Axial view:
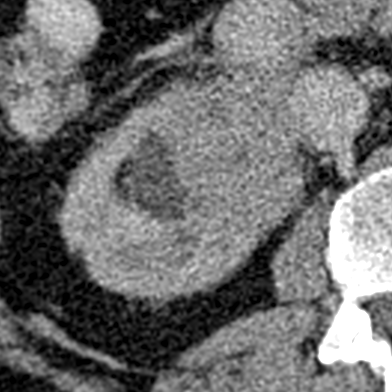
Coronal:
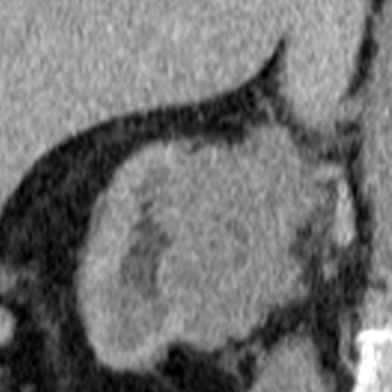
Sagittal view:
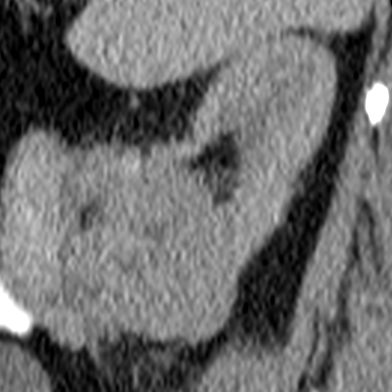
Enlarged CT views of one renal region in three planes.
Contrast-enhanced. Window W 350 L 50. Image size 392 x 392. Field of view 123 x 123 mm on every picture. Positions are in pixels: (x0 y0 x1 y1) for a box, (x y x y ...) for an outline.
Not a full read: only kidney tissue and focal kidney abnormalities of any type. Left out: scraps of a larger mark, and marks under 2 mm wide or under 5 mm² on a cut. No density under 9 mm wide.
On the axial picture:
Right kidney tissue: in two parts, outline (185 77 194 80 213 80 214 86 197 93 190 103 189 125 184 130 180 141 178 176 174 177 166 169 165 153 155 143 147 143 141 149 138 149 121 169 121 175 118 178 118 189 134 205 165 215 169 225 182 238 188 238 204 225 204 210 192 198 194 193 210 197 230 220 246 223 251 226 265 226 276 221 281 221 282 224 275 232 262 236 240 261 240 264 221 283 215 283 209 289 194 289 191 292 182 292 176 301 134 301 131 298 125 297 132 293 128 289 107 286 101 280 98 280 85 267 85 261 74 253 73 246 68 241 65 241 64 231 61 226 61 215 64 210 64 191 65 188 73 183 85 159 113 131 116 131 134 113 137 113 166 87) and (224 77 297 132), cut through its interpolar region.
[{"finding": "focal lesion", "kidney": "right", "site": "anteromedial part", "size": "48 mm", "density": "about 65 HU inside, similar to the adjacent parenchyma (60 HU)", "location": "outline (211 86 231 87 236 92 252 99 263 110 267 111 278 125 293 129 283 135 290 137 295 143 299 145 293 146 286 150 299 159 299 164 297 165 297 177 299 181 297 183 297 195 299 199 288 210 288 213 275 223 266 226 250 226 245 223 229 220 209 197 186 191 181 184 178 175 180 140 184 129 189 124 189 105 196 93)"}]
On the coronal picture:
Right kidney tissue: in two parts, outline (172 139 188 142 194 153 209 155 215 161 210 172 198 177 200 179 199 183 190 186 197 191 198 196 190 201 192 206 182 210 188 214 183 222 178 224 180 226 189 227 192 233 190 236 182 239 185 249 181 252 180 259 185 283 183 288 176 291 186 295 186 311 189 315 190 329 187 334 193 345 183 346 178 342 174 342 152 365 145 366 139 370 119 371 110 366 101 365 94 354 94 349 85 326 79 293 91 234 94 229 94 219 100 209 101 199 127 161 145 147) and (287 156 313 226).
[{"finding": "focal lesion", "kidney": "right", "site": "medial part", "size": "72 mm", "location": "outline (252 126 280 127 285 132 293 147 297 167 300 172 297 176 291 218 301 225 293 229 296 235 291 239 290 244 297 251 297 255 294 259 283 263 290 268 288 283 272 311 266 317 258 320 258 325 253 332 236 342 195 343 187 335 190 329 189 317 186 312 186 296 176 292 182 288 185 282 181 269 182 263 179 258 184 248 181 238 192 233 189 228 177 225 187 216 187 214 182 209 191 206 193 204 190 200 200 195 190 185 200 182 202 180 198 175 208 172 213 167 215 162 211 157 214 155 231 154 241 149 251 138 247 132)"}]
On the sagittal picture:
Right kidney tissue: outline (271 35 305 35 309 39 317 40 320 43 331 58 334 71 334 101 326 129 314 149 312 156 295 178 290 202 274 225 268 230 264 239 247 254 240 268 233 270 219 229 209 210 215 208 218 212 226 216 228 215 229 205 232 201 231 193 233 185 238 176 243 157 238 143 228 136 209 134 203 140 200 135 200 108 205 100 206 93 220 74 240 54).
[{"finding": "focal lesion", "kidney": "right", "site": "anterior part", "size": "67 mm", "location": "outline (161 140 176 141 177 150 185 157 189 176 202 193 211 215 220 229 234 270 235 287 221 320 210 331 193 332 184 337 153 341 133 336 131 331 120 323 108 322 108 318 121 316 105 313 95 306 95 301 102 298 104 295 100 290 94 288 82 278 90 267 87 264 87 258 95 252 95 248 92 244 95 234 80 223 102 221 105 214 111 211 112 209 106 203 91 201 96 196 93 194 84 196 80 186 70 175 80 171 80 162 83 157 90 160 109 159 114 155 130 154 138 147 150 153)"}]
Axial (176 84 301 228), coronal (174 124 303 345) and sagittal (68 138 237 343) show the same focal lesion: right kidney, anteromedial part, from the lower pole to the interpolar region, transverse 39 mm, AP 52 mm, craniocaudal 68 mm.